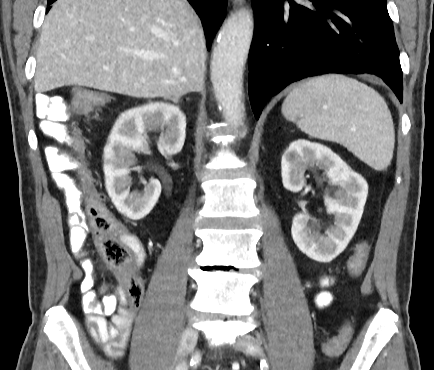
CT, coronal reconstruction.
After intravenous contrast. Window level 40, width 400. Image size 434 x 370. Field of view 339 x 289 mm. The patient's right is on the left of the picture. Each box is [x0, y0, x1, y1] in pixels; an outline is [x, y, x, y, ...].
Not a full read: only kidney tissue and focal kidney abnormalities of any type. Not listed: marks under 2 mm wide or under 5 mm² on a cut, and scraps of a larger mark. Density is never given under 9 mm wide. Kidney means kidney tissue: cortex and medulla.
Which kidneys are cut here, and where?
Right kidney tissue: [100, 100, 189, 222]. Left kidney [279, 137, 371, 264].
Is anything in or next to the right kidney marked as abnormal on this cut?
No. No focal lesion is recorded in the right kidney on this cut.
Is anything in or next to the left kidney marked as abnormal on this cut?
No. The left kidney shows no marked focal lesion here.